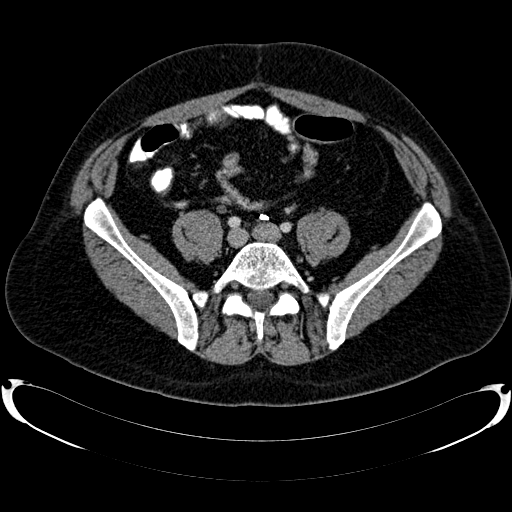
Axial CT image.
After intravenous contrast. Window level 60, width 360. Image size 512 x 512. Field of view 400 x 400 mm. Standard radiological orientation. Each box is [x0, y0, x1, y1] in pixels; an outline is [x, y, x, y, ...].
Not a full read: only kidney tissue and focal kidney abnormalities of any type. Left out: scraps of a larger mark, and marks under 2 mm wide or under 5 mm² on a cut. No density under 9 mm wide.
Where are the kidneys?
No kidney is on this slice, which lies about 7 cm below the level of the kidneys.
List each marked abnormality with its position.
None.